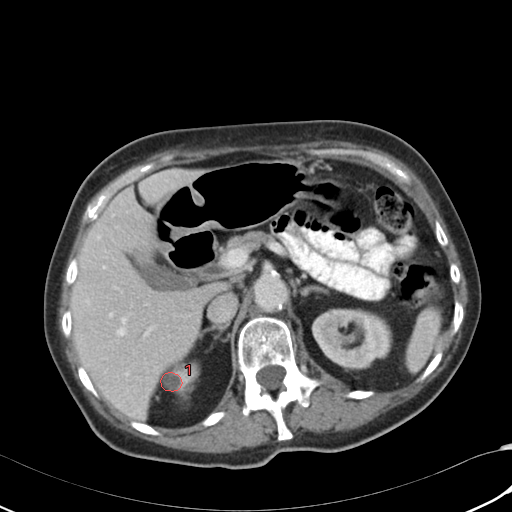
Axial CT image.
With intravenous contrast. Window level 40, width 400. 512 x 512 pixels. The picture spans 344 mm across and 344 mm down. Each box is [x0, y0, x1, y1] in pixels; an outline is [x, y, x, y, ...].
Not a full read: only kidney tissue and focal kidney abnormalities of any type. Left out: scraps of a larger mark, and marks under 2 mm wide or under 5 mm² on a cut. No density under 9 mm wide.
Right kidney tissue: outline [184, 364, 197, 364, 199, 366, 198, 375, 196, 378, 197, 382, 189, 395, 187, 396, 182, 395, 177, 397, 177, 394, 172, 392, 174, 389, 177, 389, 181, 382, 179, 378, 171, 373, 177, 367], cut through its upper pole. Left kidney [310, 308, 392, 370]; the slice crosses its upper pole.
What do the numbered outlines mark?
1. Focal abnormality of the right kidney, lateral part, 13 x 10 mm, average density 15 HU, close to water in density.
Marked but not outlined on the picture:
Focal abnormality of the right kidney, at [181, 395, 193, 403]; seen only at its margin on this cut.